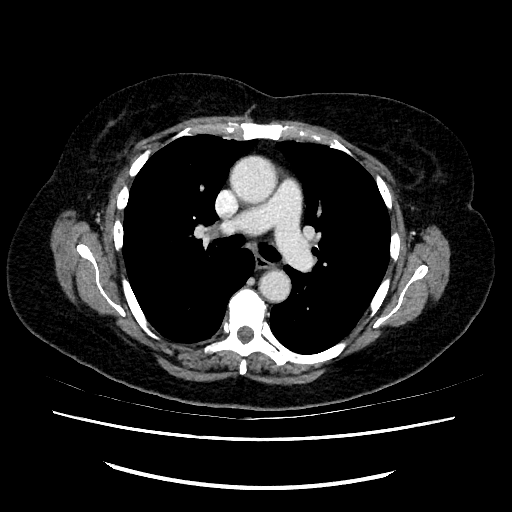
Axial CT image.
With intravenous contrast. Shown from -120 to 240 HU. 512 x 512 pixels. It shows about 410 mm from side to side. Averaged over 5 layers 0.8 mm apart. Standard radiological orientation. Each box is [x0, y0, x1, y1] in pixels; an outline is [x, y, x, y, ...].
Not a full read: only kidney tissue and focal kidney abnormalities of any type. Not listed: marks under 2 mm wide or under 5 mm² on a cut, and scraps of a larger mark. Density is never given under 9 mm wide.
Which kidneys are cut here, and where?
This slice is roughly 14 cm above the level of the kidneys and shows no kidney.
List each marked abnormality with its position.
None.